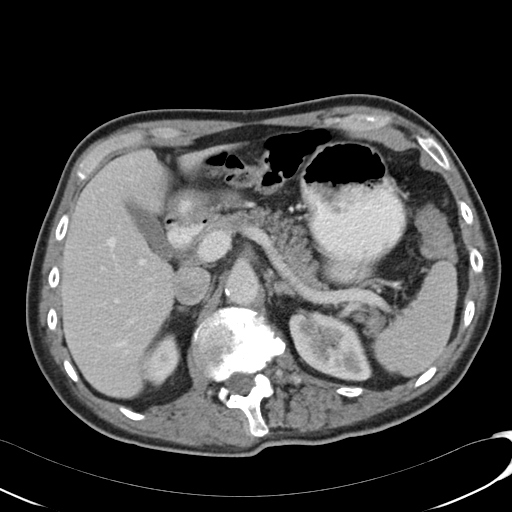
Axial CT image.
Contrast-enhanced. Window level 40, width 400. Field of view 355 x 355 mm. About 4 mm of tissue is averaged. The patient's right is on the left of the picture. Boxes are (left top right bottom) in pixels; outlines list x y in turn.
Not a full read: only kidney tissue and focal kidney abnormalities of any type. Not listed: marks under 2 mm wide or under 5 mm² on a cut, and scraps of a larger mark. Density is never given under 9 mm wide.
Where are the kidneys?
Right kidney tissue: outline (167 338 172 338 174 340 176 345 177 361 175 366 166 378 161 383 155 383 149 377 150 358 152 353 159 344 164 339), at the level of its upper pole. Left kidney tissue: outline (314 313 323 314 330 319 346 323 354 329 361 342 362 349 370 364 370 373 366 379 352 380 330 376 322 371 319 371 311 367 299 356 291 335 290 320 295 315 309 317); the slice crosses its upper pole.
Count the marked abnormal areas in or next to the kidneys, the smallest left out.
None.
No focal lesion is recorded in either kidney on this cut.